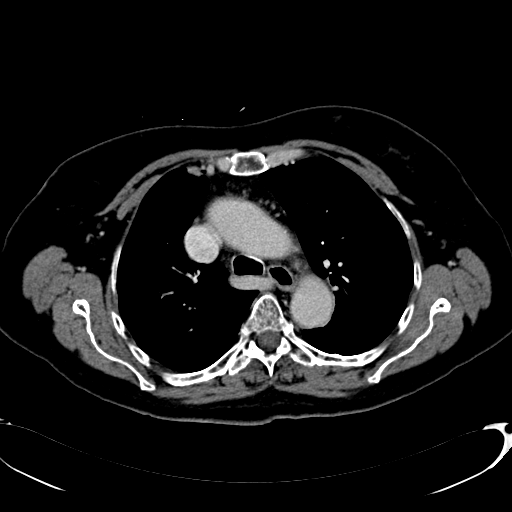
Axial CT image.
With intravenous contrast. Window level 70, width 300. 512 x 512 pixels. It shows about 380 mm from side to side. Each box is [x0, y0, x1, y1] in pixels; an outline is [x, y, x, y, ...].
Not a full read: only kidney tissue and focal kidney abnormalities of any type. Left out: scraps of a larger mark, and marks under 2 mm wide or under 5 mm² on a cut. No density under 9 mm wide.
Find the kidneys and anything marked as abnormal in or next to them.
The slice lies above the level of the kidneys, by about 19 cm; no kidney tissue is cut.